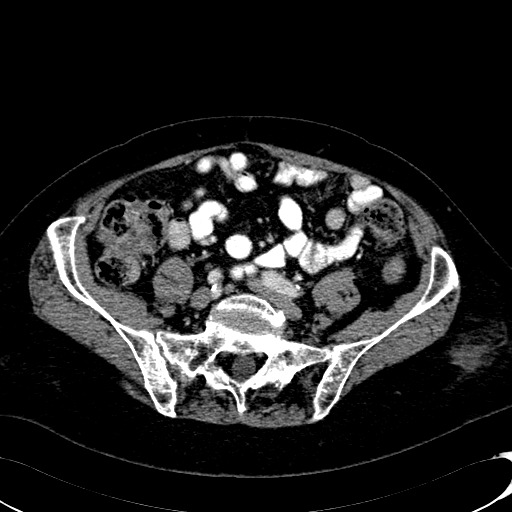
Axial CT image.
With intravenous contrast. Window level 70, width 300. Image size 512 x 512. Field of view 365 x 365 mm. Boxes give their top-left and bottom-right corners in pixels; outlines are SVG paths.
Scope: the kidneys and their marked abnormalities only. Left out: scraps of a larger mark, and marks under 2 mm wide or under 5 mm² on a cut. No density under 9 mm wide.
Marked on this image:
The slice lies below the level of the kidneys, by about 4 cm; no kidney tissue is cut.